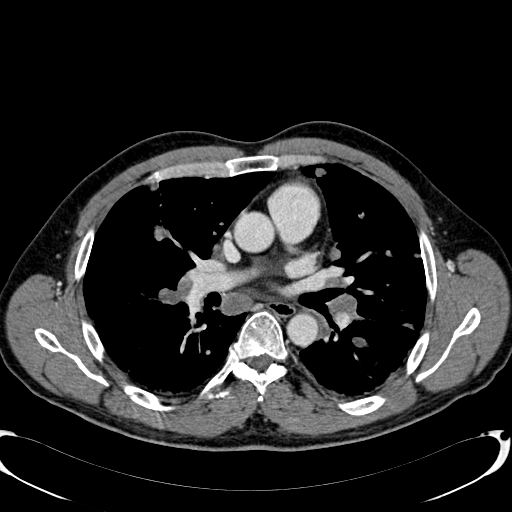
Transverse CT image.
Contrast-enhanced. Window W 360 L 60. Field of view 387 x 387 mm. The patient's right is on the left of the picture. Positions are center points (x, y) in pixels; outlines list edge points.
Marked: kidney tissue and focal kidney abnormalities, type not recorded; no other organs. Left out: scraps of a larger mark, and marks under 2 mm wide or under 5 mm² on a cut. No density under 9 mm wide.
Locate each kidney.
No kidney is on this slice, which lies about 13 cm above the level of the kidney.
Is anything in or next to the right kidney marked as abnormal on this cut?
No.
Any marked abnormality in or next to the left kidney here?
No.